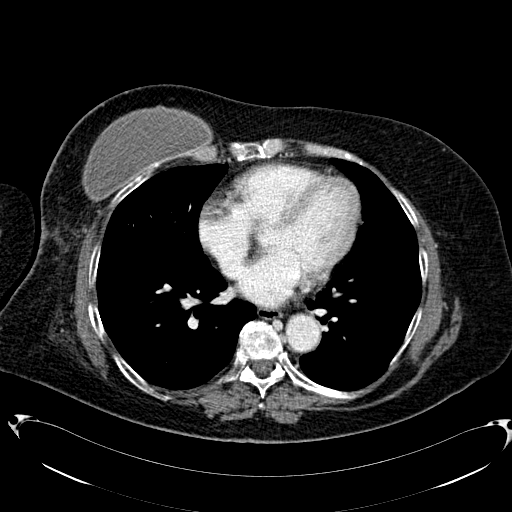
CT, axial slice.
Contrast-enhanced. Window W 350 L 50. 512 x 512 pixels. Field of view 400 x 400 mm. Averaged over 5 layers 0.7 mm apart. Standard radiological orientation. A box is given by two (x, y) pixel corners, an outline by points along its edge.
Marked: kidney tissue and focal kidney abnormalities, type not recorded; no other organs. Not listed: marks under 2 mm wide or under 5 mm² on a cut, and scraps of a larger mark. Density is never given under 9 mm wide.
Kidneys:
The slice lies above the level of the kidneys, by roughly 11 cm; no kidney tissue is cut.